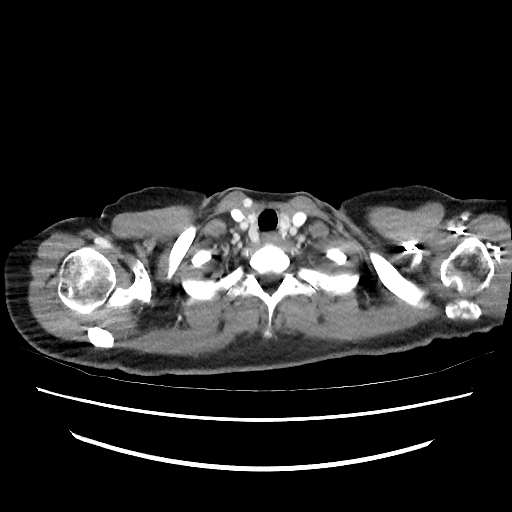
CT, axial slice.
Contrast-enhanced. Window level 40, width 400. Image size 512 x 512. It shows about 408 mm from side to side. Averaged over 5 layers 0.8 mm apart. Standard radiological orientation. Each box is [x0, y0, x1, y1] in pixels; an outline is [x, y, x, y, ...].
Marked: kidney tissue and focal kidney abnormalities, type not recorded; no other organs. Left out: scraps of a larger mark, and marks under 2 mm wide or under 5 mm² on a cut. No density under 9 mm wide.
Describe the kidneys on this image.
No kidney is on this slice, which lies roughly 26 cm above the level of the kidneys.